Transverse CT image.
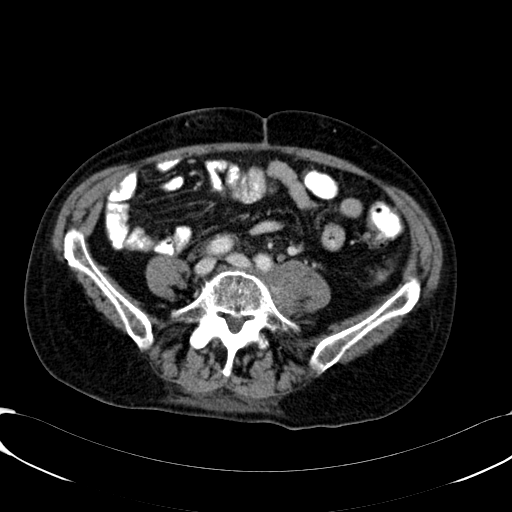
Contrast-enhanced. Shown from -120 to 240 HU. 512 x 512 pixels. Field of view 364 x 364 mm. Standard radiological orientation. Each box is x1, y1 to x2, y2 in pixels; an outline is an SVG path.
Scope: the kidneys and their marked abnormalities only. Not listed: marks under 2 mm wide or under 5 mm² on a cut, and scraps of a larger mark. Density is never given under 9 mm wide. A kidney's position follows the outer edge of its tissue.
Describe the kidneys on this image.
This slice is roughly 3 cm below the level of the kidneys and shows no kidney.